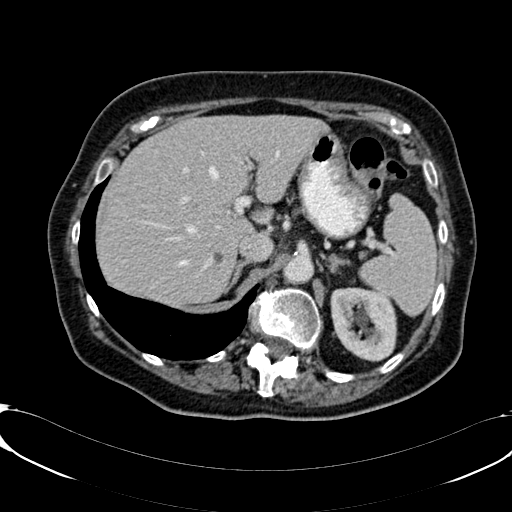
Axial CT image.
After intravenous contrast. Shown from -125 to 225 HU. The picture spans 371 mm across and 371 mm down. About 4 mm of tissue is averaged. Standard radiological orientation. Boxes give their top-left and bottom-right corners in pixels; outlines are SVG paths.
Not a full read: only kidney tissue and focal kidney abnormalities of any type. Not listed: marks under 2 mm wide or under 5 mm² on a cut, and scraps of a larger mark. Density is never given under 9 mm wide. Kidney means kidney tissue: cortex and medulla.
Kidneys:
The right kidney is not seen on this cut. Left kidney tissue: x1=328 y1=286 x2=399 y2=364; the slice crosses its upper pole.